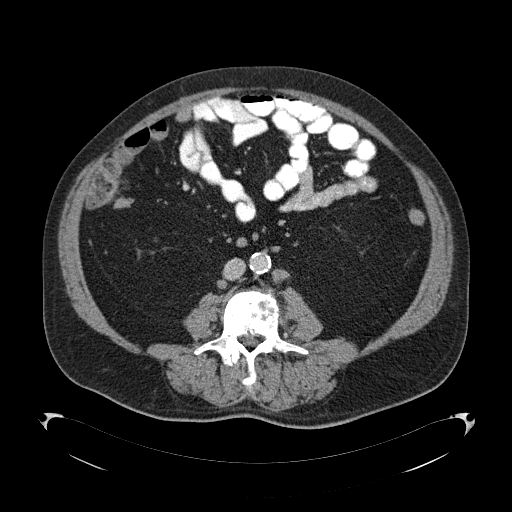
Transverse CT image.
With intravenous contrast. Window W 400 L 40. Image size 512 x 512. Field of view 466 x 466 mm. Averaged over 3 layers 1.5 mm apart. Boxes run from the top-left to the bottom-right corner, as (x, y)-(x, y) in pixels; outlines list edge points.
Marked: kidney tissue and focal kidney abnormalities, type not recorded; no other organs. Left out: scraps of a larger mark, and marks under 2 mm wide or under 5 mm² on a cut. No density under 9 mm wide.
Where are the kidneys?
No kidney is on this slice, which lies less than 3 cm below the level of the kidneys.
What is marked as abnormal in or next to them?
None.